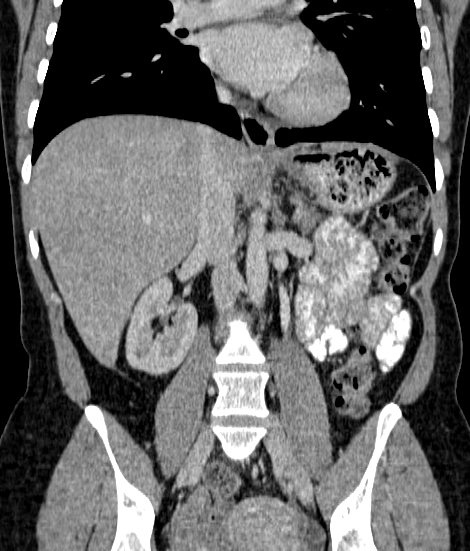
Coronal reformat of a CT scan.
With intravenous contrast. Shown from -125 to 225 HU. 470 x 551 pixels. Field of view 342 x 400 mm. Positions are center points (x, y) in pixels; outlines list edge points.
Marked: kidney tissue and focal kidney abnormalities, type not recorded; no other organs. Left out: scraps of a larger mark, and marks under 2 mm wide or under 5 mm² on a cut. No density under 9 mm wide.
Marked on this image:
Right kidney tissue: outline (158, 279) (171, 279) (171, 295) (169, 301) (161, 305) (164, 306) (159, 317) (155, 318) (153, 322) (149, 324) (154, 329) (153, 331) (160, 332) (164, 329) (165, 326) (172, 327) (174, 323) (174, 314) (179, 306) (183, 303) (193, 304) (198, 314) (198, 324) (197, 331) (194, 334) (193, 341) (189, 348) (189, 351) (184, 361) (179, 367) (168, 374) (163, 374) (161, 376) (151, 376) (143, 370) (130, 369) (129, 364) (126, 361) (125, 341) (128, 331) (130, 314) (136, 306) (136, 302) (142, 298) (143, 294) (146, 292) (148, 287) (156, 283). No left kidney on this image.
No focal lesion is recorded in the right kidney on this cut.